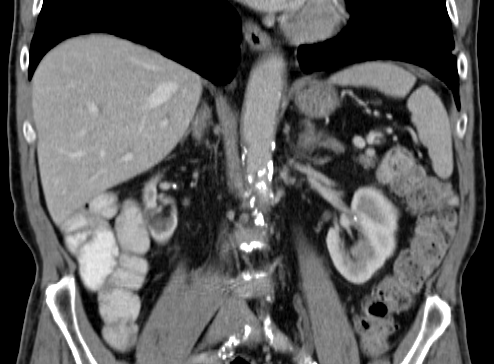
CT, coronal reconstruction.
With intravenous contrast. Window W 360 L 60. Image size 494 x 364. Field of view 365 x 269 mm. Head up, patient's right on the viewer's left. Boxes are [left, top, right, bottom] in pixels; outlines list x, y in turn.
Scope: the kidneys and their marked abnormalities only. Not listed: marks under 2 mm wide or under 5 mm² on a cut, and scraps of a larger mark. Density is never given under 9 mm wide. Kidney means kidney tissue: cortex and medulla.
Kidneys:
Right kidney tissue: in two parts, outline [150, 183, 155, 183, 156, 185, 156, 197, 160, 211, 156, 211, 153, 208, 148, 208, 144, 210, 144, 196, 143, 195] and outline [161, 213, 174, 214, 177, 218, 177, 225, 174, 229, 174, 232, 167, 242, 156, 241, 153, 235, 148, 229, 148, 226, 150, 226, 152, 228, 155, 229, 159, 226, 161, 221, 158, 219]. Left kidney tissue: outline [365, 186, 378, 190, 391, 202, 397, 212, 397, 228, 395, 232, 395, 249, 390, 258, 372, 276, 372, 278, 368, 282, 361, 286, 357, 286, 348, 282, 334, 266, 334, 263, 327, 249, 326, 239, 330, 228, 338, 224, 341, 227, 341, 237, 344, 242, 344, 246, 347, 250, 348, 250, 358, 240, 359, 234, 352, 224, 352, 200, 357, 189].
Abnormality of the right kidney, 1.7 x 1.2 cm, at [142, 206, 162, 230]; about 20 HU inside, hypodense to the adjacent parenchyma (75 HU).
No focal abnormality is marked in the left kidney on this image.